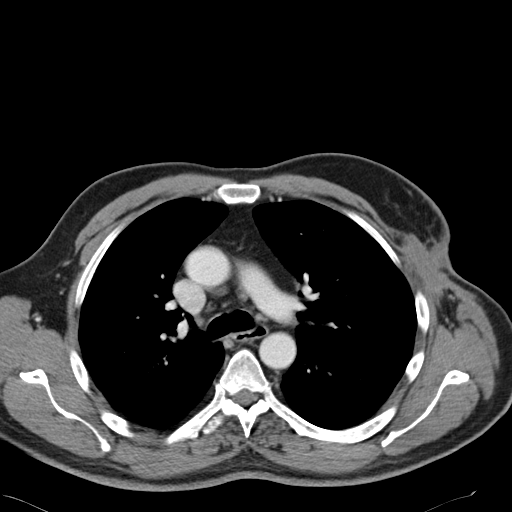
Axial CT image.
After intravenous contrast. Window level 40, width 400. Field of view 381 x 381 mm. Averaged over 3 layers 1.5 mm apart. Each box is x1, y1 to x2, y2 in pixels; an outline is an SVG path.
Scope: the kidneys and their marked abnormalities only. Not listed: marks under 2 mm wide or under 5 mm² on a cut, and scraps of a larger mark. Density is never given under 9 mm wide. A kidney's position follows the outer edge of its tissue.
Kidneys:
This slice is roughly 17 cm above the level of the kidneys and shows no kidney.